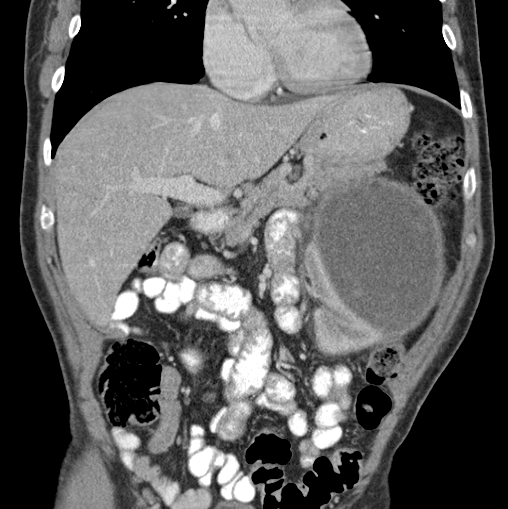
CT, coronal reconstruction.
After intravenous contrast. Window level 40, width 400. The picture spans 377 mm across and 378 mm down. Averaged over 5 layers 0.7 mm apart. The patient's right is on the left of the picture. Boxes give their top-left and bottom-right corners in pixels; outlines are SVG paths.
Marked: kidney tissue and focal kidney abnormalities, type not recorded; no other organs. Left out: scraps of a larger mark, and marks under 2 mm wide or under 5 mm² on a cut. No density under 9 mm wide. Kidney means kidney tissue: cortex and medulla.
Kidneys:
No right kidney on this image. Left kidney tissue: outline M308 218L311 219L314 230V251L316 257L324 268L330 282L336 290L338 299L360 319L382 333L389 334L390 337L355 347L341 354H327L322 350L315 328L313 284L305 265L307 250L305 235Z.
| Finding and side | Description | Size on this cut | Attenuation | Position |
|---|---|---|---|---|
| lesion, left kidney | - | 12.2 x 9.4 cm | about 20 HU inside, darker than the nearby kidney tissue (about 90 HU) | outline M357 175H369L388 179L421 199L434 218L445 246L442 263L440 266V295L433 302L421 323L397 335L384 334L377 331L362 320L357 318L349 309L338 300L337 294L330 283L324 269L318 262L314 252V231L309 216L313 207L321 197L341 185L349 178Z |